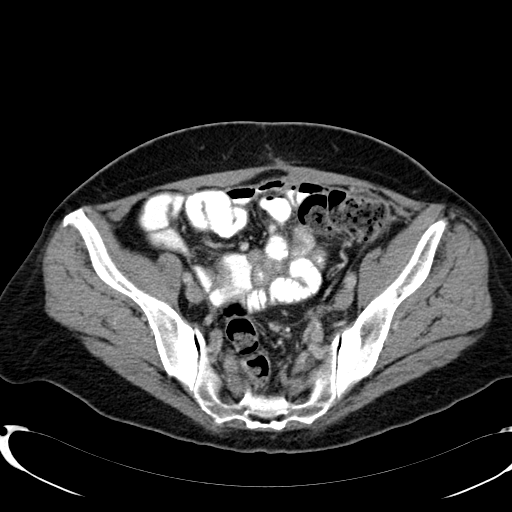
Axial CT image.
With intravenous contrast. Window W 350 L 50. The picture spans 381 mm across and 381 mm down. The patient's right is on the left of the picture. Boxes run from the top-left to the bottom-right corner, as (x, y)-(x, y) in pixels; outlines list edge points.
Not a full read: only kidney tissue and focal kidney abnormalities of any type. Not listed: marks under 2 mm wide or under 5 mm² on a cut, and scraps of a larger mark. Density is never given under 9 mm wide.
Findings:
The slice lies below the level of the kidneys, by roughly 9 cm; no kidney tissue is cut.